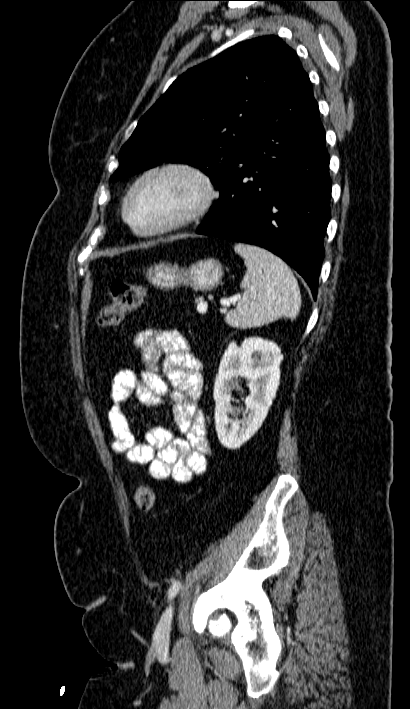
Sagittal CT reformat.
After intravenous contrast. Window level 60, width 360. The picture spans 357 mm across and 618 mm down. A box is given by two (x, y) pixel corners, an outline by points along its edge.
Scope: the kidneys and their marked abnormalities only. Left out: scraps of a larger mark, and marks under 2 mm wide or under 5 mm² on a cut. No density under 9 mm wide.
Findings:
The left renal parenchyma is at (211, 336)-(284, 451).
Focal abnormality of the left kidney, 10 by 7 mm, at (249, 350)-(263, 361). Focal abnormality of the left kidney, at (267, 351)-(278, 359); only its edge is cut here.
Impression: two marked focal abnormalities on this image.